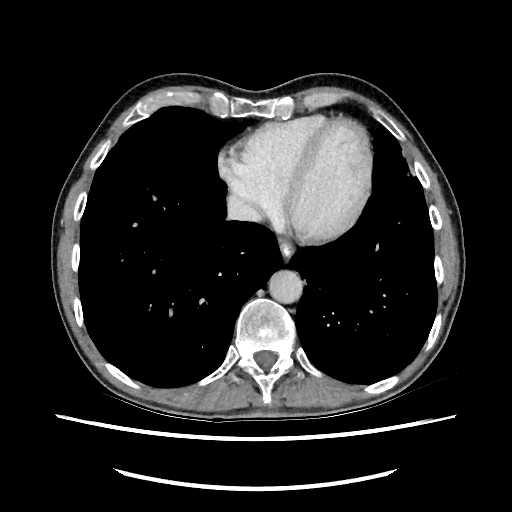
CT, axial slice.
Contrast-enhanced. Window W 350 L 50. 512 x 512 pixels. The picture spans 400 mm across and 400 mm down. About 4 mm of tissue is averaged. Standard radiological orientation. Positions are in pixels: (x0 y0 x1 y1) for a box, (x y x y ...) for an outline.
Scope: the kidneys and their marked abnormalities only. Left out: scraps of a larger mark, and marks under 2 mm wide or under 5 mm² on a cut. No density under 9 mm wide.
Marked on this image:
No kidney is on this slice, which lies about 5 cm above the level of the kidneys.